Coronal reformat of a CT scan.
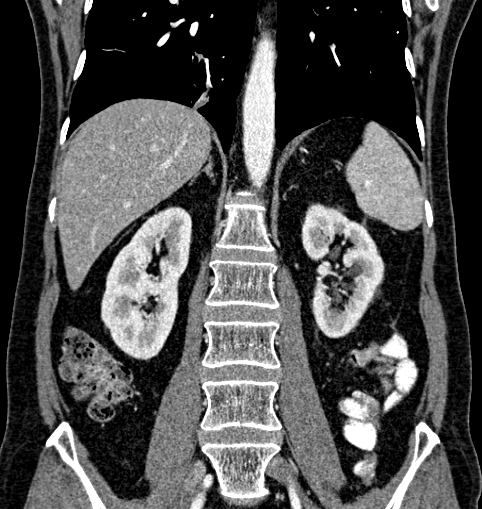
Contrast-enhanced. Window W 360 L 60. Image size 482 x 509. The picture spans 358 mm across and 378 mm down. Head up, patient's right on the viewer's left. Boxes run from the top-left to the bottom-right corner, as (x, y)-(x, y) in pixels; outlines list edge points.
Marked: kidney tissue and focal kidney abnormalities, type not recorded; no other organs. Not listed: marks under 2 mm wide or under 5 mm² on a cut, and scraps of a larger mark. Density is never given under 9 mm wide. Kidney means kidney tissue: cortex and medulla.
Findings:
Right kidney tissue: (99, 205)-(194, 362). Left kidney (300, 203)-(386, 341).
No focal abnormality is marked in either kidney on this image.